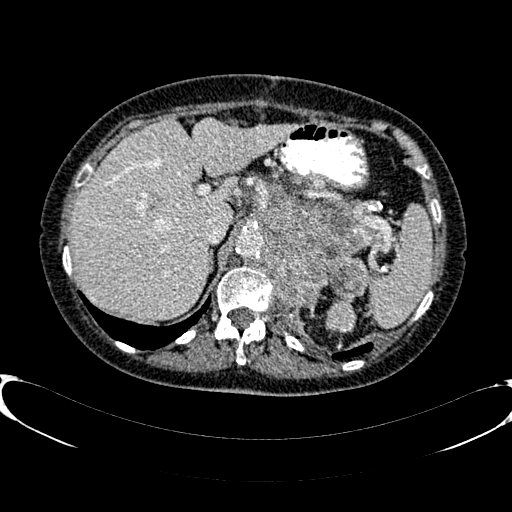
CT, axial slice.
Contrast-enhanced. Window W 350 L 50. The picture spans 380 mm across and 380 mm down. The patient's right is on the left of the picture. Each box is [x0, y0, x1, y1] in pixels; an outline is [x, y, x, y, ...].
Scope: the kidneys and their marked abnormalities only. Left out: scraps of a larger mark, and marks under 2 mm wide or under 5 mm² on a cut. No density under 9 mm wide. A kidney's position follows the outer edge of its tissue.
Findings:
No kidney is on this slice, which lies about 3 cm above the level of the kidney.